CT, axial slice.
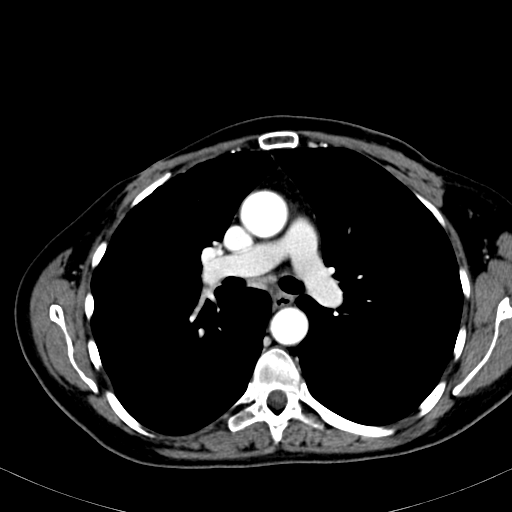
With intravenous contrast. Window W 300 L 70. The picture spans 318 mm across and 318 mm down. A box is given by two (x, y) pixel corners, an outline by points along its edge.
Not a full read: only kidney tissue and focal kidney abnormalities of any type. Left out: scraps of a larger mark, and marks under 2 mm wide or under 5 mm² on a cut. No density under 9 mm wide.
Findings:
No kidney is on this slice, which lies about 15 cm above the level of the kidneys.